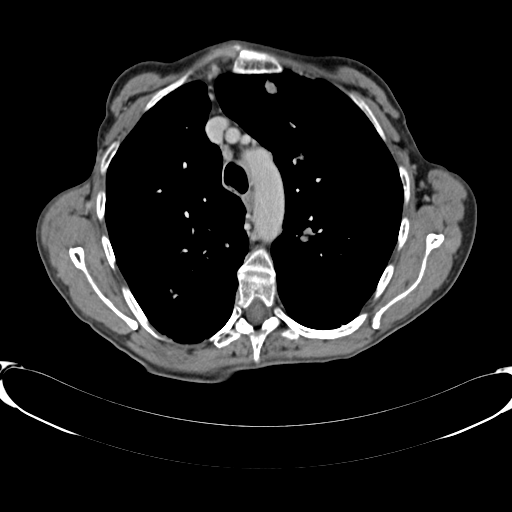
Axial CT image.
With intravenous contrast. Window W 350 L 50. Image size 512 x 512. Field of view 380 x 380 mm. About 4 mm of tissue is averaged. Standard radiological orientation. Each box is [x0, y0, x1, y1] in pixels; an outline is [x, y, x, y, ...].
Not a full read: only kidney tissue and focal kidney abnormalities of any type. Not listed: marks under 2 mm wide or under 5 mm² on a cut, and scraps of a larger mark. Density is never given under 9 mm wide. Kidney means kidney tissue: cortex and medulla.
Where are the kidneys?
This slice is roughly 16 cm above the level of the kidneys and shows no kidney.
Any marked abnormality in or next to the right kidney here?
No.
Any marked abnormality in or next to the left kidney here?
No.